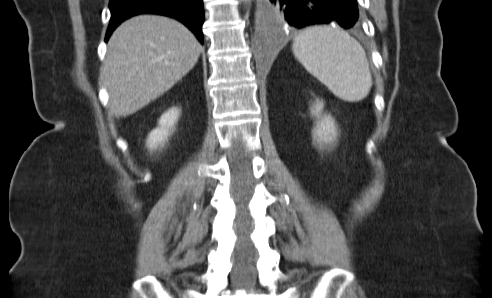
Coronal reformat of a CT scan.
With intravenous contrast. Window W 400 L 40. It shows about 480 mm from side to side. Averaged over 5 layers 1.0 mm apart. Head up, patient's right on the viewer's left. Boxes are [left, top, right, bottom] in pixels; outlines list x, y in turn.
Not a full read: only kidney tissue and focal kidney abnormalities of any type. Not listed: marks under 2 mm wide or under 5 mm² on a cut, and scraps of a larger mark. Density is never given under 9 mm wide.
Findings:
Right kidney tissue: outline [171, 109, 177, 109, 178, 111, 178, 117, 172, 129, 172, 132, 170, 133, 167, 140, 162, 143, 160, 146, 151, 146, 149, 143, 149, 138, 152, 131, 159, 124, 160, 119, 163, 114]. Left kidney tissue: outline [316, 104, 319, 104, 321, 106, 325, 114, 332, 117, 333, 121, 335, 123, 335, 132, 333, 141, 317, 141, 316, 140, 316, 133, 315, 132, 317, 128, 317, 119, 314, 114, 314, 107].
No abnormality is recorded in either kidney on this cut.